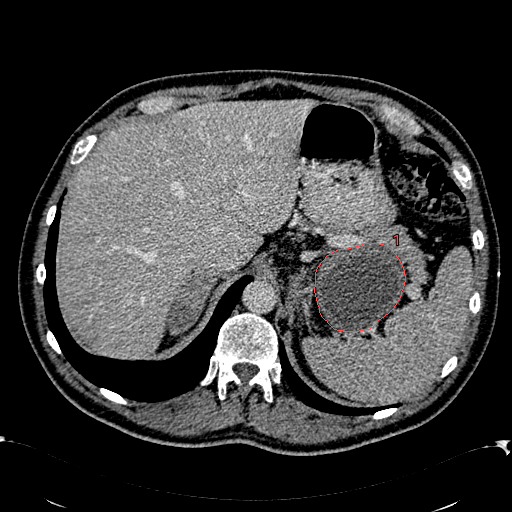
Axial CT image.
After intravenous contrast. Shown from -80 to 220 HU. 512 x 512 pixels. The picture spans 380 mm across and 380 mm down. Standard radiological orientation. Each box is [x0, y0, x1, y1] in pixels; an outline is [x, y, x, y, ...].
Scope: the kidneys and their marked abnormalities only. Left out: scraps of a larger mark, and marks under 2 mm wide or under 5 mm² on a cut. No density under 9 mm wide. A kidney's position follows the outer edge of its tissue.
No right kidney on this image. On the left, this cut meets only the abnormality; it joins the kidney tissue on other slices.
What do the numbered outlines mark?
1. The left kidney has an abnormality of 71 x 62 mm, about 25 HU inside.